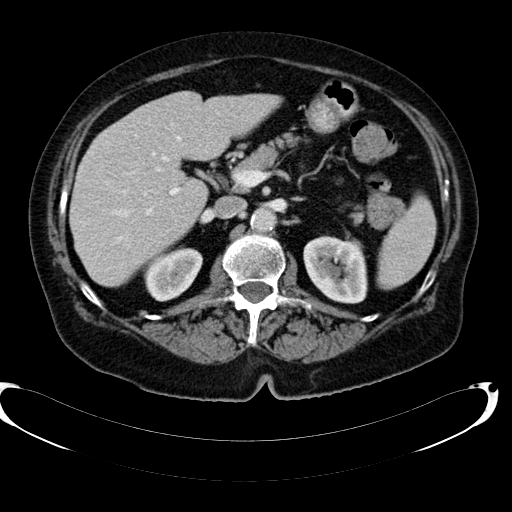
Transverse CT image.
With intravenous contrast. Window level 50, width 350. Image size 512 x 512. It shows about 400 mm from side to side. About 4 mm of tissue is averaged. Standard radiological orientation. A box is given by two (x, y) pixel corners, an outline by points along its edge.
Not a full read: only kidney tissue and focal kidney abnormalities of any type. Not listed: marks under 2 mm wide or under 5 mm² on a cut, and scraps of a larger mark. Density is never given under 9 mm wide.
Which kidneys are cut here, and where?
The right renal parenchyma is at (143, 246)-(205, 304); the slice crosses its upper pole. The left renal parenchyma is at (301, 234)-(369, 305); the slice crosses its upper pole.
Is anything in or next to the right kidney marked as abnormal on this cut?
None to list on this cut.
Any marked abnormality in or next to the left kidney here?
None to list on this cut.